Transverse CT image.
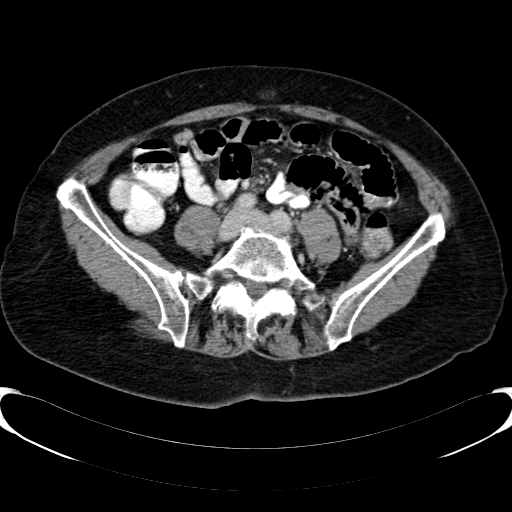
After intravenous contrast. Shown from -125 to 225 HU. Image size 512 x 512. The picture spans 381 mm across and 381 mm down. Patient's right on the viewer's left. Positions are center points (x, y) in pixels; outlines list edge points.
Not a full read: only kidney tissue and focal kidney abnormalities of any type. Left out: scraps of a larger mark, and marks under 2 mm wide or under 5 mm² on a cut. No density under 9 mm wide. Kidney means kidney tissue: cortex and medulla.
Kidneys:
This slice is less than 3 cm below the level of the kidneys and shows no kidney.